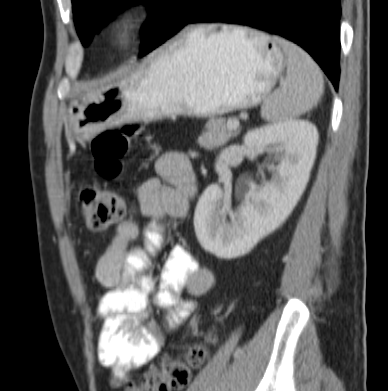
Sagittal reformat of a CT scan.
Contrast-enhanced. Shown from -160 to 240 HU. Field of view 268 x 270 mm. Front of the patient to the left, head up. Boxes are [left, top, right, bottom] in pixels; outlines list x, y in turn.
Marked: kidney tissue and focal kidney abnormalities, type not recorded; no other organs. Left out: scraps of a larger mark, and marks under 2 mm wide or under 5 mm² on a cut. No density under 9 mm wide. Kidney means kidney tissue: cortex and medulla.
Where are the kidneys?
Left kidney tissue: [192, 118, 320, 260].
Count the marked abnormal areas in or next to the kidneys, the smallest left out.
None.
No focal abnormality is marked in the left kidney on this image.